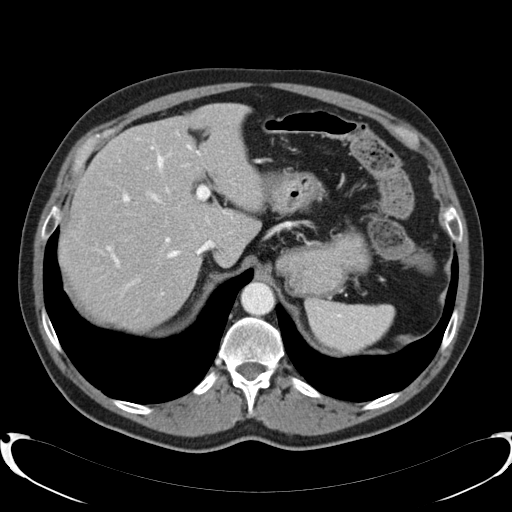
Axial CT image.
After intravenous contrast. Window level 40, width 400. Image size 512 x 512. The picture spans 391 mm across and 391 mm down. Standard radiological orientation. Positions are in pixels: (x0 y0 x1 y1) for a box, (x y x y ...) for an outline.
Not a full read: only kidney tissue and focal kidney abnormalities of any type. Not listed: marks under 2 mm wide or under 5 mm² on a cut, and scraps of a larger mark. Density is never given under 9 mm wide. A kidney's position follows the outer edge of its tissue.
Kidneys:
This slice is about 3 cm above the level of the kidney and shows no kidney.